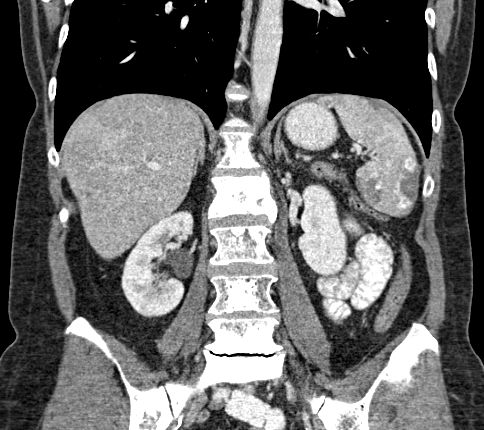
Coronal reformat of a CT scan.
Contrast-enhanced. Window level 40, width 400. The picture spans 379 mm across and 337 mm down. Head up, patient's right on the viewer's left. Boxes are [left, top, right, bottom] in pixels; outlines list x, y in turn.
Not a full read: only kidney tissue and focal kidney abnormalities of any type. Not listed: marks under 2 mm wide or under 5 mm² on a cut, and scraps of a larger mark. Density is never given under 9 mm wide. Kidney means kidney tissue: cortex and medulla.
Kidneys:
The right renal parenchyma is at [120, 210, 195, 317]. Left kidney tissue: [296, 185, 348, 276].
No lesion is recorded in either kidney on this cut.